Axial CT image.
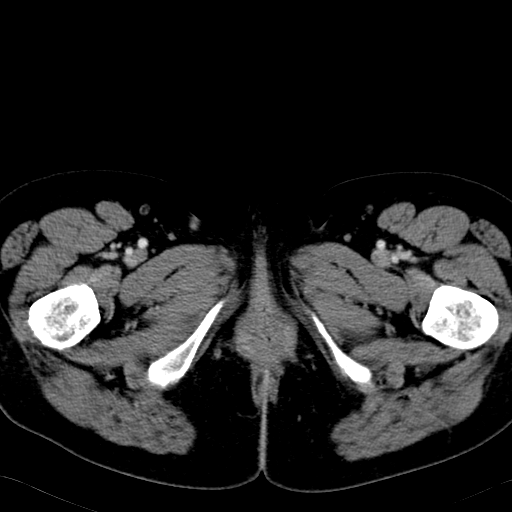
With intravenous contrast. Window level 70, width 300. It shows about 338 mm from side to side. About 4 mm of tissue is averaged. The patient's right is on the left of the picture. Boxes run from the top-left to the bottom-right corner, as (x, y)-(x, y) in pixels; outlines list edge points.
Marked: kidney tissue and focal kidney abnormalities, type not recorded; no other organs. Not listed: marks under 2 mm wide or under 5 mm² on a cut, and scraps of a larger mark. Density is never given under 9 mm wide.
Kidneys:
The slice lies below the level of the kidneys, by about 22 cm; no kidney tissue is cut.